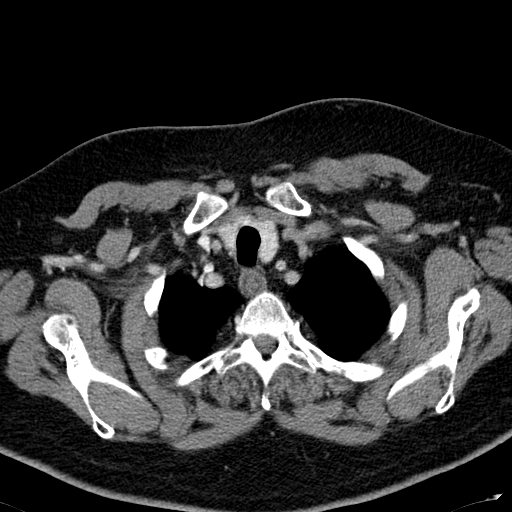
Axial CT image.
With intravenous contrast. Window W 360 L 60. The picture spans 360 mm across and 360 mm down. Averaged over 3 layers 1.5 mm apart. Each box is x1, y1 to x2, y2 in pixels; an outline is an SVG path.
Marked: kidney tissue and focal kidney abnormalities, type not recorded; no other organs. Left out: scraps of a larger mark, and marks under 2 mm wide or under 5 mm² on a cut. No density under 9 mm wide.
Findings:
No kidney is on this slice, which lies about 25 cm above the level of the kidneys.